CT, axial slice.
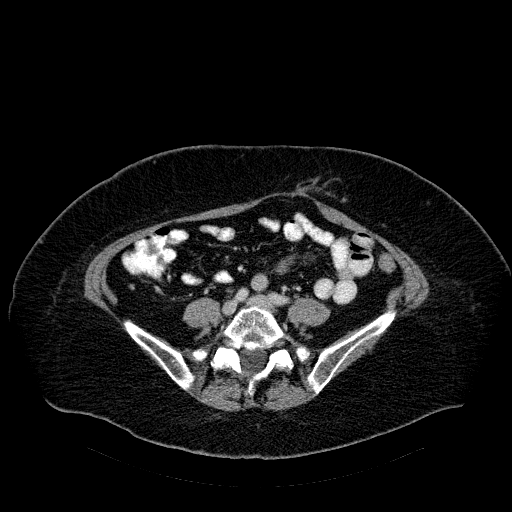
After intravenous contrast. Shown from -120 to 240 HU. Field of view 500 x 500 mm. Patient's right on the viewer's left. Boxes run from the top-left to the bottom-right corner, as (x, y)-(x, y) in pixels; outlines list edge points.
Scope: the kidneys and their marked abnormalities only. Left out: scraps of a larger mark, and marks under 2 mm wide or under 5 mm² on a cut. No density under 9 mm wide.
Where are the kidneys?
No kidney is on this slice, which lies about 7 cm below the level of the kidneys.
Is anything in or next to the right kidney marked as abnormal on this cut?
No.
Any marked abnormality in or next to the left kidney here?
No.